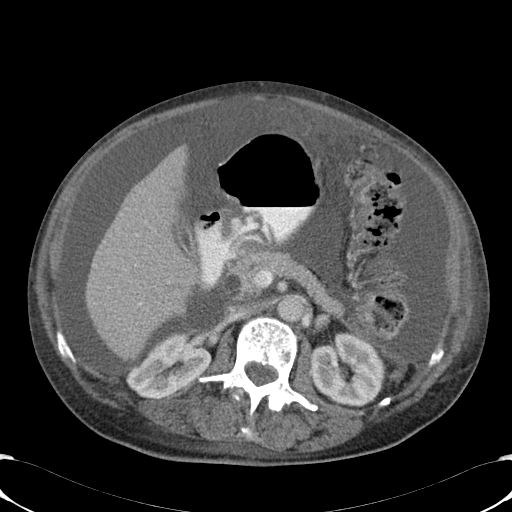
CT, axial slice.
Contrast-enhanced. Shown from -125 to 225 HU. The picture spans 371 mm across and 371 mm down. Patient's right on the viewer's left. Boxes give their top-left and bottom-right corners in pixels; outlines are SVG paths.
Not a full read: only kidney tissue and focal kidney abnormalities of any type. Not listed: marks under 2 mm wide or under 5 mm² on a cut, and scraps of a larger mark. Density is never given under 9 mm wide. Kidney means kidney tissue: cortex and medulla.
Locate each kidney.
Right kidney x1=126 y1=333 x2=213 y2=401. The left renal parenchyma is at x1=310 y1=331 x2=384 y2=408.
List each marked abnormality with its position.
No abnormality is recorded in either kidney on this cut.